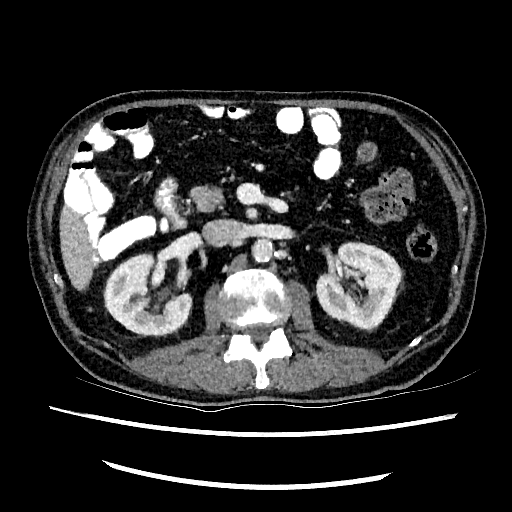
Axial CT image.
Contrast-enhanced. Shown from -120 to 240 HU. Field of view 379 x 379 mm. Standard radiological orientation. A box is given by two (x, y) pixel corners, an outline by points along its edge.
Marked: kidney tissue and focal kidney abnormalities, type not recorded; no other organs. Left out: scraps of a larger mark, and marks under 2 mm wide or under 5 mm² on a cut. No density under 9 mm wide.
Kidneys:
Right kidney tissue: (103, 252)-(194, 338); the slice crosses its interpolar region. The left renal parenchyma is at (314, 241)-(403, 332), at the level of its interpolar region.
Focal abnormality of the right kidney, 11 x 9 mm, at (128, 292)-(144, 306); about 20 HU inside, darker than the nearby kidney tissue (about 165 HU).
No focal abnormality is marked in the left kidney on this image.